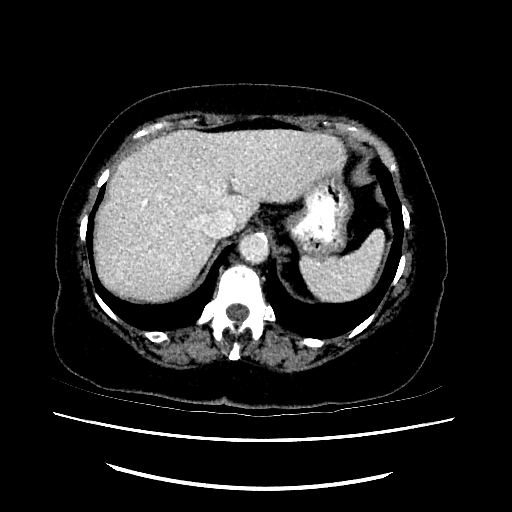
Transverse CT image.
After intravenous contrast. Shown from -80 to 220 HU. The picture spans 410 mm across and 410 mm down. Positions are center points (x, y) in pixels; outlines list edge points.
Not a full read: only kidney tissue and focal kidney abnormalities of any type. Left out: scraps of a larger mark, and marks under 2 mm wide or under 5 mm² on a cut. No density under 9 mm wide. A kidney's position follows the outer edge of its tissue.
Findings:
No kidney is on this slice, which lies less than 3 cm above the level of the kidneys.